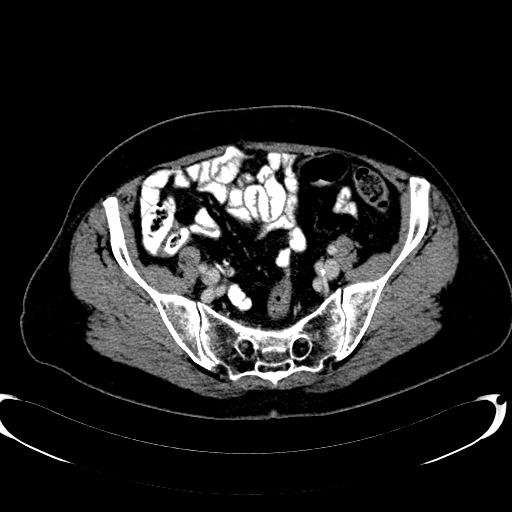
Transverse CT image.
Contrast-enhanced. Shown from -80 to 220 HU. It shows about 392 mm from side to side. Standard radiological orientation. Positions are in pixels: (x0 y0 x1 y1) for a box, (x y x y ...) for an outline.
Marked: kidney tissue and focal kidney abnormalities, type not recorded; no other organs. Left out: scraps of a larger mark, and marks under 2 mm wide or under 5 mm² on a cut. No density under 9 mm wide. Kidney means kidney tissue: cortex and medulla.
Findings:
This slice is about 8 cm below the level of the kidneys and shows no kidney.